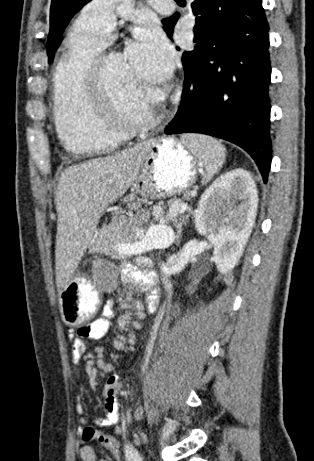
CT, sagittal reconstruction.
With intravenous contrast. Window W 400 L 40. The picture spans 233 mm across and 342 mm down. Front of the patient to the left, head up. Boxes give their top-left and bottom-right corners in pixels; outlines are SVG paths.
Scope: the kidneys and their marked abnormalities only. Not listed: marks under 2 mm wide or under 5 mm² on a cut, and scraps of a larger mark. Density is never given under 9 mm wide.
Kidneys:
Left kidney tissue: outline M238 168L249 170L252 173L254 180L256 182L258 191V207L256 221L254 223L248 243L245 246V250L237 266L228 273L219 274L217 266L214 262V252L210 242L206 236L200 234L196 229L194 222L195 210L199 204V201L203 193L211 186L214 181H216L226 172Z.
No focal abnormality is marked in the left kidney on this image.